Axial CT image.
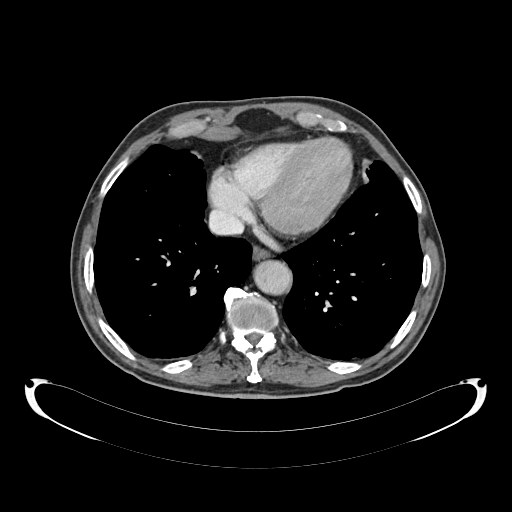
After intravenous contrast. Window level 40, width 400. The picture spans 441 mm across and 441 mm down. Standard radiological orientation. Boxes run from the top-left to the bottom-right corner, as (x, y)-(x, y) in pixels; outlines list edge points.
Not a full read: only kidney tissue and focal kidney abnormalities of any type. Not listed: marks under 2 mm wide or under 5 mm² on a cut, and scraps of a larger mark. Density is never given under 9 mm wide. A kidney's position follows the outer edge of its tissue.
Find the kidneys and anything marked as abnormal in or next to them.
This slice is roughly 6 cm above the level of the kidneys and shows no kidney.